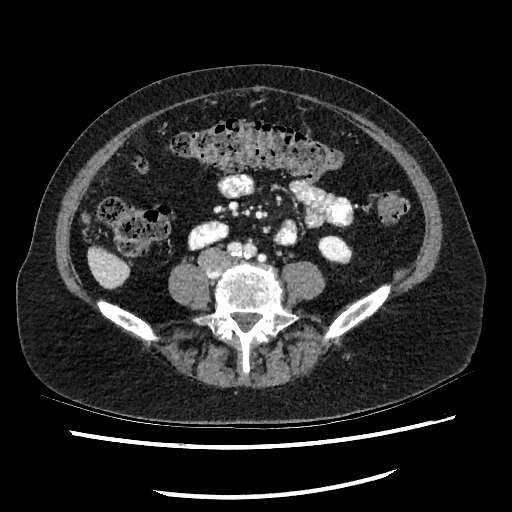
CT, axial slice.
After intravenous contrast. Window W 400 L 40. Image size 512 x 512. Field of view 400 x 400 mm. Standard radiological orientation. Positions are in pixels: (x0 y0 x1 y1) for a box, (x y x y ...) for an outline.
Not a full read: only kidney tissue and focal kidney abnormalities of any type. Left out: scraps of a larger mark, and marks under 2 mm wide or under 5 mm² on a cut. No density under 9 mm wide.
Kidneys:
No right kidney on this image. Left kidney tissue: outline (326 237 337 237 347 244 347 248 351 251 349 262 347 264 342 264 340 261 339 262 331 260 321 250 320 247 321 241 323 238), cut through its lower pole.
The left kidney shows no marked focal abnormality here.